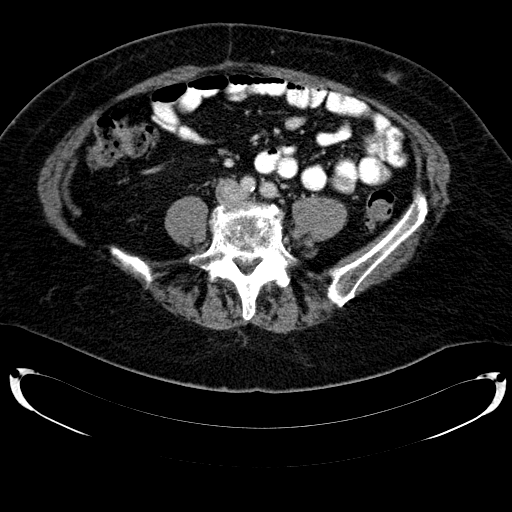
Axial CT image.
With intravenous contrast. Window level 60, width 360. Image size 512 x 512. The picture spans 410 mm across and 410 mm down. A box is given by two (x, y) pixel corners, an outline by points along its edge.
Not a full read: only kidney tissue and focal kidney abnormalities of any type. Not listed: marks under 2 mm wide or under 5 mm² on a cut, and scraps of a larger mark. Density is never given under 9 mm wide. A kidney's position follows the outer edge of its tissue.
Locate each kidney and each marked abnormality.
No kidney is on this slice, which lies less than 3 cm below the level of the kidney.